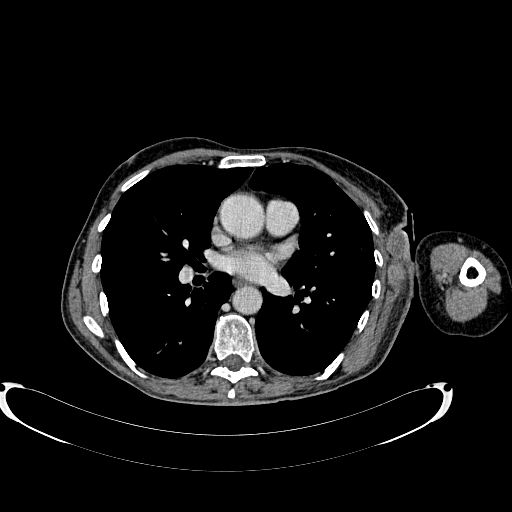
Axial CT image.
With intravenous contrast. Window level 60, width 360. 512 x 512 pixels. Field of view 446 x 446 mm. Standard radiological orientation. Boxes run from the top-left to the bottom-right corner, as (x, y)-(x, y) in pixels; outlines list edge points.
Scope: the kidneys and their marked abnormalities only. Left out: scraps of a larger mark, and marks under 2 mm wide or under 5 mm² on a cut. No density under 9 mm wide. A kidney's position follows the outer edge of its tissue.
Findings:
This slice is roughly 14 cm above the level of the kidneys and shows no kidney.